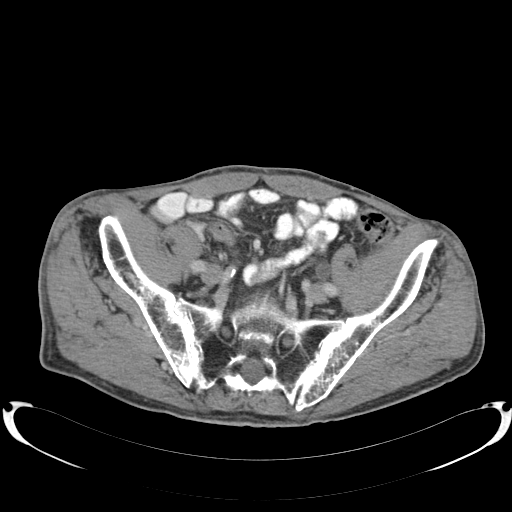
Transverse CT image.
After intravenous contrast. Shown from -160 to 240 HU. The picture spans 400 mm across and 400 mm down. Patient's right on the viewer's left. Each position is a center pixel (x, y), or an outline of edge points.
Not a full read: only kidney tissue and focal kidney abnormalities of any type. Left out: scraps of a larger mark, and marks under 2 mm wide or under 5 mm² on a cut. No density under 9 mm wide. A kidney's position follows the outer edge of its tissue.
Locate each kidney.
The slice lies below the level of the kidneys, by about 8 cm; no kidney tissue is cut.
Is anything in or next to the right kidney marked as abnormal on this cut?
No.
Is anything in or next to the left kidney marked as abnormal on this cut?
No.